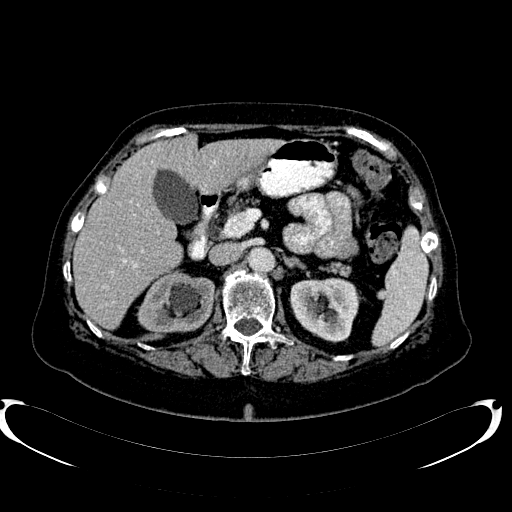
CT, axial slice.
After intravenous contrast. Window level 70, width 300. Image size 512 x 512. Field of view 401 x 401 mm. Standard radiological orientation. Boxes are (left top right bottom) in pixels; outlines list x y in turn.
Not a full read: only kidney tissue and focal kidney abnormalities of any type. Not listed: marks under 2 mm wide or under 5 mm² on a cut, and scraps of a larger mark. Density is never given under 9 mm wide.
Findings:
The right renal parenchyma is at (138 271 216 334). The left renal parenchyma is at (289 276 361 344); the slice crosses its upper pole.
No focal lesion is recorded in either kidney on this cut.